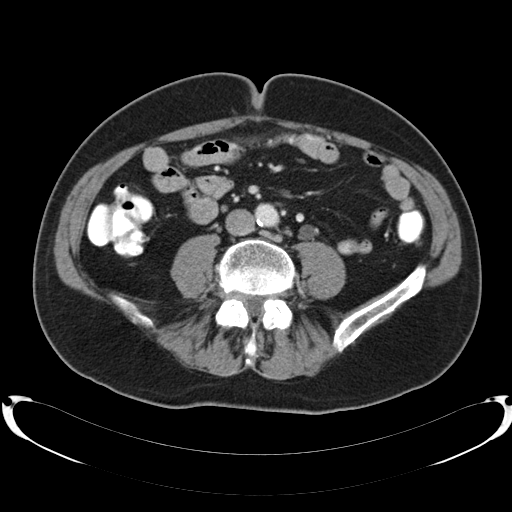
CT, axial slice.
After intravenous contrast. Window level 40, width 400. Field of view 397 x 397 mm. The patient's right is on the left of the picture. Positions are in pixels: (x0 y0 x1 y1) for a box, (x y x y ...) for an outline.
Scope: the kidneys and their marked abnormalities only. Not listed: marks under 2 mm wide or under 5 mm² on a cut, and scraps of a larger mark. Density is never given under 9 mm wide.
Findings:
The slice lies below the level of the kidneys, by less than 3 cm; no kidney tissue is cut.